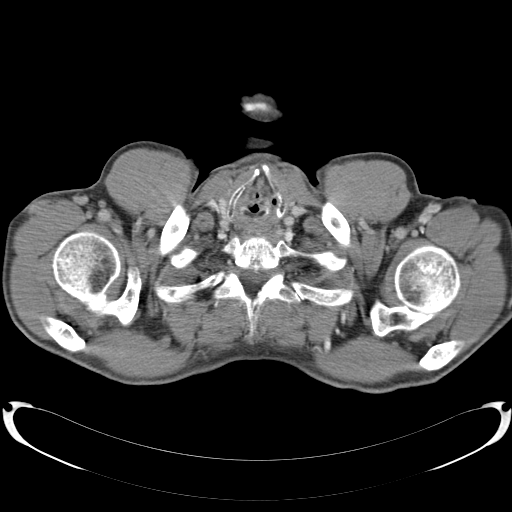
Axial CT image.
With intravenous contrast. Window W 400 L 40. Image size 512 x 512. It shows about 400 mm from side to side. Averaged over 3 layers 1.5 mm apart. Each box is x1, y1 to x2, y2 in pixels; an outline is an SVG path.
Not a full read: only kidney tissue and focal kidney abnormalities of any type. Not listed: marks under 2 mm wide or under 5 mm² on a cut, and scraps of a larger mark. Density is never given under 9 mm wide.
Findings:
No kidney is on this slice, which lies about 22 cm above the level of the kidneys.